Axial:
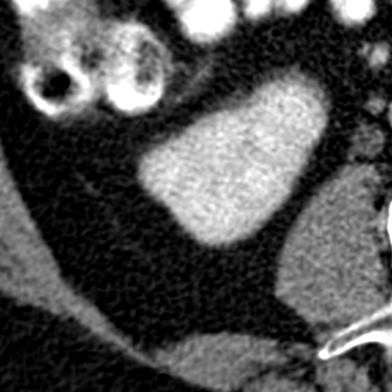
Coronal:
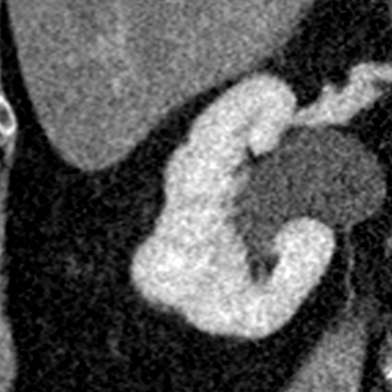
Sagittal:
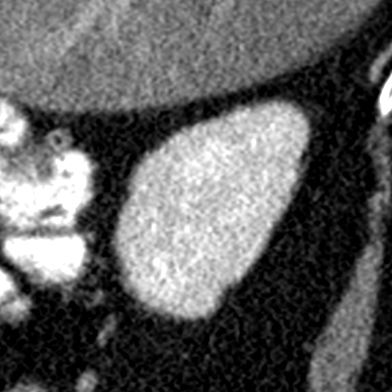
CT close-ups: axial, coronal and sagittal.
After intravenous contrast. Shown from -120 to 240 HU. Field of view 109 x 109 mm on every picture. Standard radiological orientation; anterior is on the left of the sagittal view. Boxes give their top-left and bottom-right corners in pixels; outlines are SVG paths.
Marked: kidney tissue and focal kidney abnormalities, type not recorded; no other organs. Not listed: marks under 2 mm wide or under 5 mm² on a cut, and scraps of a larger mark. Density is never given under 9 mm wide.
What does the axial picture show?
Right kidney x1=137 y1=73 x2=329 y2=246; the slice crosses its lower third.
The right kidney shows no marked lesion here.
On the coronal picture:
Right kidney x1=132 y1=72 x2=339 y2=342.
No lesion is recorded in the right kidney on this cut.
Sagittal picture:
Right kidney tissue: x1=115 y1=103 x2=313 y2=319.
The right kidney shows no marked lesion here.